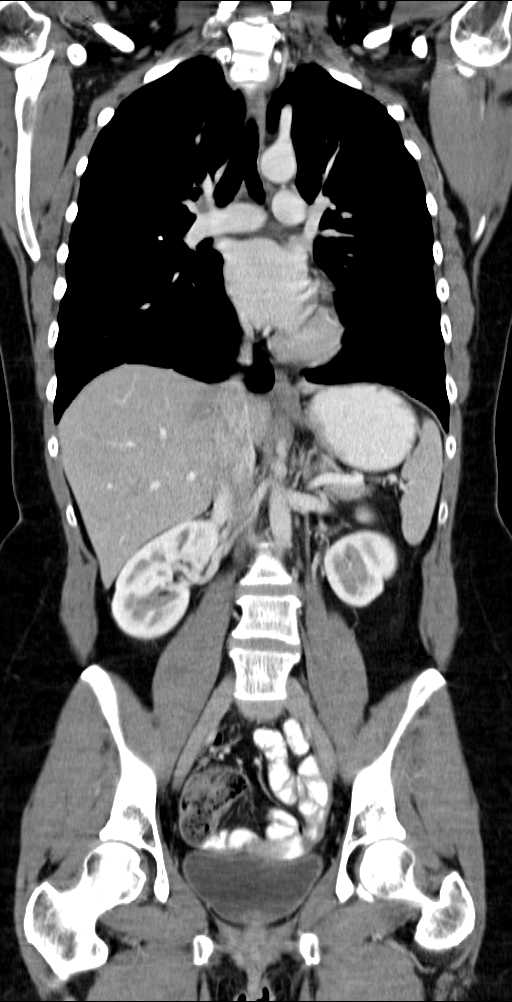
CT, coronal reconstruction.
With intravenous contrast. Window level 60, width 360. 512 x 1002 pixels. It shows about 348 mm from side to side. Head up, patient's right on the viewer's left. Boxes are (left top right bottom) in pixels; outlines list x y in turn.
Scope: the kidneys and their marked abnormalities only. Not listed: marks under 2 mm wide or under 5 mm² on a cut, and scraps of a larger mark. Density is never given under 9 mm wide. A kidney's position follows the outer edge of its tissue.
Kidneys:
Right kidney (109 519 220 642). Left kidney (322 530 399 609).
No lesion is recorded in either kidney on this cut.